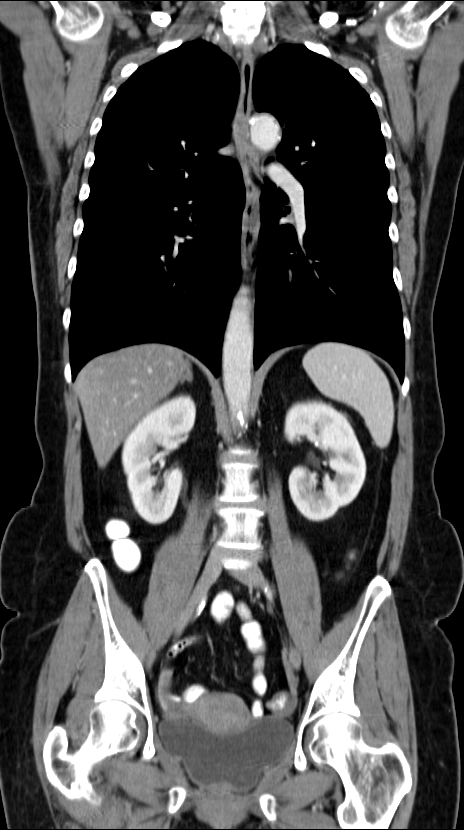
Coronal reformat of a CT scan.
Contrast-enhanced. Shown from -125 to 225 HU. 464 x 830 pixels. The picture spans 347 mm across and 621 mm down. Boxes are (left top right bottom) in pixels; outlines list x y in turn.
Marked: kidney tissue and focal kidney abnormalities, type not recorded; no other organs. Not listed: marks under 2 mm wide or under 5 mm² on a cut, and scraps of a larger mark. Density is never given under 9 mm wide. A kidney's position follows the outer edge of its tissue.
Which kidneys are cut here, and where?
The right renal parenchyma is at (120 394 198 527). Left kidney (283 400 368 524).
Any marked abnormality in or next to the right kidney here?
No. No lesion is recorded in the right kidney on this cut.
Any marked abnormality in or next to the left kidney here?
None to list on this cut.